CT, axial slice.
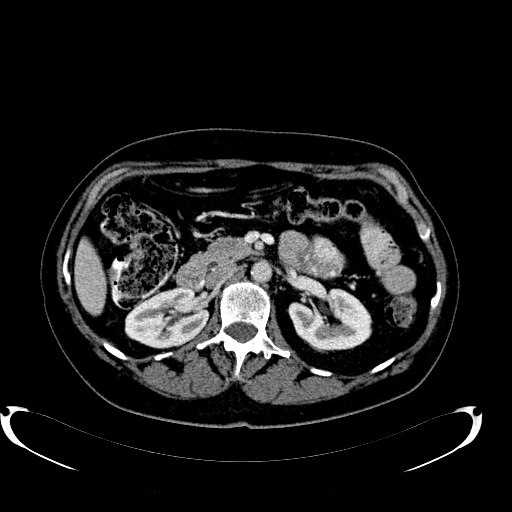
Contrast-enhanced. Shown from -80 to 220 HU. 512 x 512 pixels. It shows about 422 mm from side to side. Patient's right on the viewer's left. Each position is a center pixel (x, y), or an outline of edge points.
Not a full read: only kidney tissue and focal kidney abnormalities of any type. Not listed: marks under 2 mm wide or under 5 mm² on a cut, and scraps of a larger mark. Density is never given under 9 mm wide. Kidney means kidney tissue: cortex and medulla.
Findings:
Right kidney tissue: outline (175, 289) (192, 290) (195, 300) (194, 302) (190, 303) (186, 311) (182, 313) (167, 313) (165, 315) (165, 317) (170, 318) (169, 324) (175, 324) (179, 322) (182, 318) (188, 317) (189, 315) (196, 313) (199, 309) (204, 309) (205, 311) (209, 312) (209, 319) (207, 320) (204, 329) (194, 339) (186, 343) (183, 343) (180, 346) (158, 349) (151, 346) (146, 346) (139, 341) (131, 339) (126, 332) (127, 315) (138, 305) (149, 300) (155, 295) (158, 295) (161, 292), cut through its middle third. Left kidney tissue: outline (330, 290) (343, 290) (348, 292) (350, 295) (357, 298) (368, 311) (371, 319) (372, 332) (369, 339) (362, 345) (348, 349) (333, 349) (332, 351) (324, 351) (323, 349) (318, 349) (309, 345) (307, 342) (297, 335) (294, 324) (292, 323) (289, 314) (289, 307) (292, 302) (301, 303) (302, 305) (312, 309) (314, 312) (318, 313) (326, 323) (332, 326) (336, 326) (341, 323) (341, 321) (337, 318) (336, 315) (336, 308) (334, 307) (335, 305) (330, 298), at the level of its middle third.
No abnormality is recorded in either kidney on this cut.